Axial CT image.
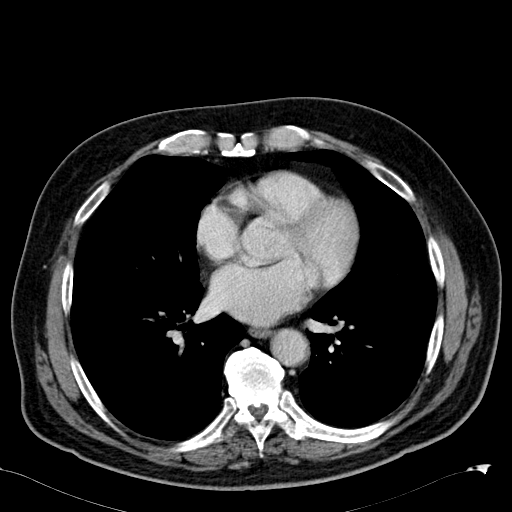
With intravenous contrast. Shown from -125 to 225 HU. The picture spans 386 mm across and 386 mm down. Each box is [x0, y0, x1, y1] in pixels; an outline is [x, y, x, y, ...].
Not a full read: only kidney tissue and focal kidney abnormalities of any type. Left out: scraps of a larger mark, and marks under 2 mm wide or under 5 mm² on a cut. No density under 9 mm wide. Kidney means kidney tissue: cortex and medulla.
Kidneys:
The slice lies above the level of the kidney, by about 14 cm; no kidney tissue is cut.